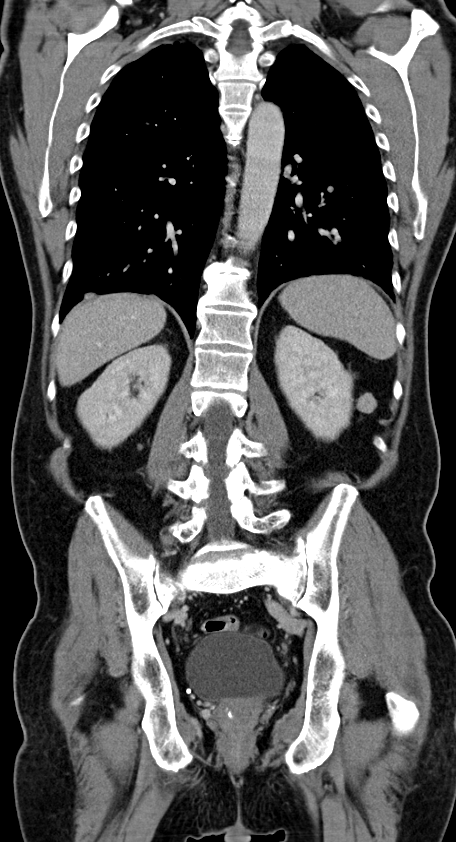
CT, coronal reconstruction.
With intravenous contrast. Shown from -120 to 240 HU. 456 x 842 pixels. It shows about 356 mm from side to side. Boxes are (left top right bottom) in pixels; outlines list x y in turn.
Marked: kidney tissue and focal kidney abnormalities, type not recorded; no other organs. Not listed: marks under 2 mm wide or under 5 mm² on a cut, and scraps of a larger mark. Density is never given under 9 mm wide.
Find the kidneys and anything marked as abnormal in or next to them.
Right kidney tissue: outline (150 345 163 346 167 350 169 355 169 371 163 392 154 407 135 431 117 446 112 448 104 447 100 445 92 435 86 431 81 425 77 403 86 390 96 381 108 366 132 350 140 349). Left kidney tissue: outline (287 326 295 326 325 343 334 353 342 368 353 383 352 390 354 395 354 409 352 415 349 418 348 425 345 426 342 432 333 439 324 440 317 437 305 425 291 407 279 382 276 361 277 341 282 330).
Abnormality of the left kidney, lateral lower pole, 1.7 x 1.5 cm, outline (368 392 371 392 375 395 374 398 377 403 376 404 377 407 375 409 375 411 371 414 361 412 358 409 359 400 363 395); average density 90 HU, above the adjacent parenchyma (50 HU).
No focal abnormality is marked in the right kidney on this image.